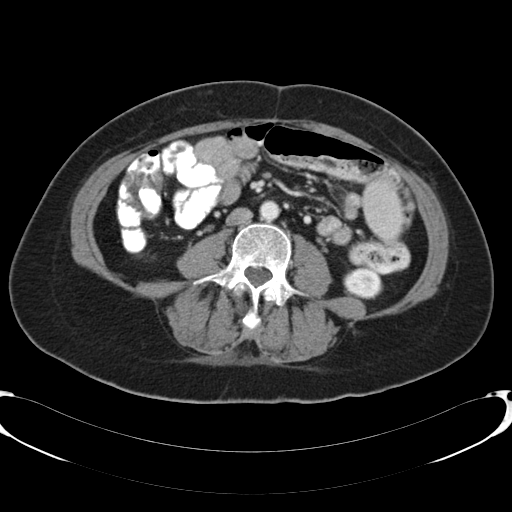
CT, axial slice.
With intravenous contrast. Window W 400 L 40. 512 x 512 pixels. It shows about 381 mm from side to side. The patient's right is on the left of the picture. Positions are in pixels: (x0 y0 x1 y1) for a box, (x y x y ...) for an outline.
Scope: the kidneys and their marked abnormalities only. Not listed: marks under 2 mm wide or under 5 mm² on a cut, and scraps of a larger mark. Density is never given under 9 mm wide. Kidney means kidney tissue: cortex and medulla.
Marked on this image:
The right kidney is not seen on this cut. The left renal parenchyma is at (342 267 384 300), at the level of its lower third.
No focal abnormality is marked in the left kidney on this image.